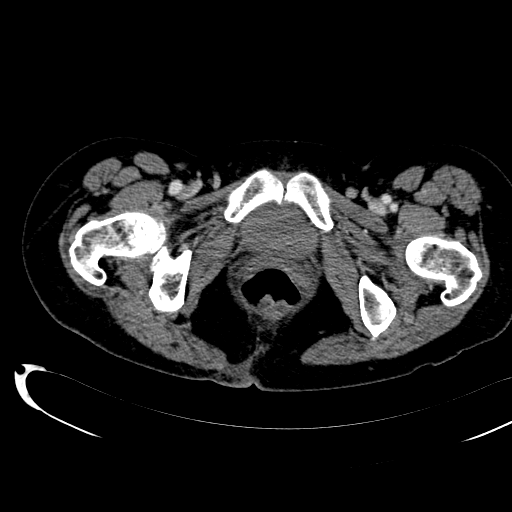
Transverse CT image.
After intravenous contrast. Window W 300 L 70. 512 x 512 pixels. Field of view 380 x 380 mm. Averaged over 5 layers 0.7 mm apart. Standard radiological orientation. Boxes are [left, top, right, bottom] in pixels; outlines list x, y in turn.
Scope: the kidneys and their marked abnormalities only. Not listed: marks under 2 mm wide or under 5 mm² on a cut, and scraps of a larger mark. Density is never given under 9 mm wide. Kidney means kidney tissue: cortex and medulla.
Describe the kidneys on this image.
No kidney is on this slice, which lies about 22 cm below the level of the kidneys.